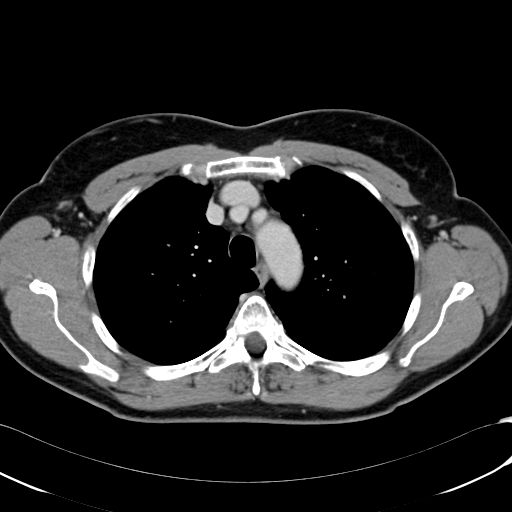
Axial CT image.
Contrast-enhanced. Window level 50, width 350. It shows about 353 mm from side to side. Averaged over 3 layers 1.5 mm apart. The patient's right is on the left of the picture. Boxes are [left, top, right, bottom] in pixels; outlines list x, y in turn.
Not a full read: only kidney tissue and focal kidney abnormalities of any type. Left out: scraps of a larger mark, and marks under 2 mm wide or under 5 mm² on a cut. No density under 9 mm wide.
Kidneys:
This slice is about 20 cm above the level of the kidneys and shows no kidney.